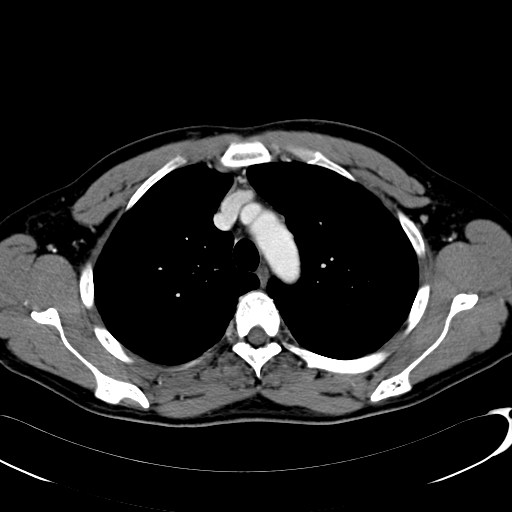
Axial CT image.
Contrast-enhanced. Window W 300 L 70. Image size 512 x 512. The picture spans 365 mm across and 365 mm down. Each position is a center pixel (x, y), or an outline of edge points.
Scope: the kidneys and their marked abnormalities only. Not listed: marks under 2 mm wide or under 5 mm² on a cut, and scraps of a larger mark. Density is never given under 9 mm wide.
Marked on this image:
No kidney is on this slice, which lies roughly 21 cm above the level of the kidneys.